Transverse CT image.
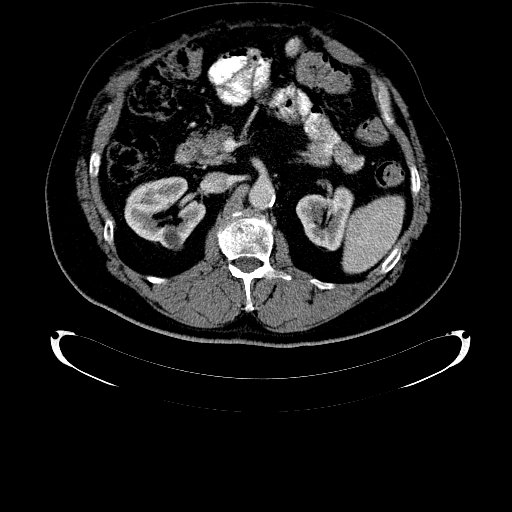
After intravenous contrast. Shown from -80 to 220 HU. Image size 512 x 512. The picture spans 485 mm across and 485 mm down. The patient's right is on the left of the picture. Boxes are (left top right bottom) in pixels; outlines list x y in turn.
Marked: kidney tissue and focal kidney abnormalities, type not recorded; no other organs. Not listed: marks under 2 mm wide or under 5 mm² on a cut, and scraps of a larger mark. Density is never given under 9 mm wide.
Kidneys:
Right kidney tissue: in two parts, outline (170 177 184 178 188 186 187 191 178 200 173 203 170 203 167 207 156 212 152 216 155 227 159 229 164 228 163 239 169 246 168 249 162 247 158 242 152 242 136 233 129 226 125 218 125 208 127 206 129 196 135 189 145 184 158 181 159 179) and outline (192 202 197 202 199 204 204 205 206 212 202 221 194 228 188 236 188 238 182 243 176 227 183 220 182 218 179 216 179 213). Left kidney tissue: outline (338 188 345 188 352 193 354 200 352 208 350 209 348 215 344 218 344 222 342 224 343 236 341 245 336 250 328 250 309 240 296 212 296 207 302 198 306 195 317 194 332 200), at the level of its upper pole.
Lesion of the right kidney, posterior part, 2.3 x 1.6 cm, at (162 225 183 250); average density 20 HU, lower than the kidney tissue beside it (about 110 HU).
The left kidney shows no marked lesion here.